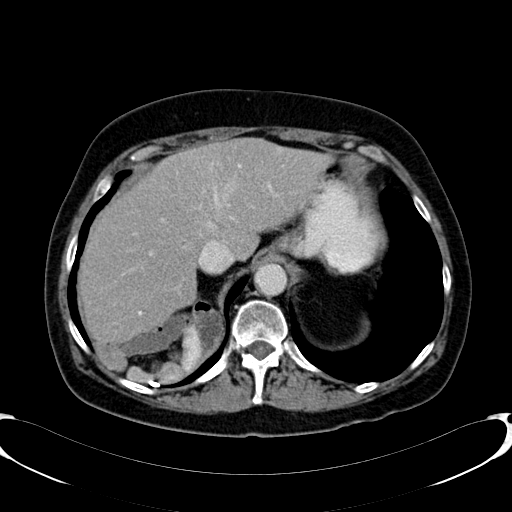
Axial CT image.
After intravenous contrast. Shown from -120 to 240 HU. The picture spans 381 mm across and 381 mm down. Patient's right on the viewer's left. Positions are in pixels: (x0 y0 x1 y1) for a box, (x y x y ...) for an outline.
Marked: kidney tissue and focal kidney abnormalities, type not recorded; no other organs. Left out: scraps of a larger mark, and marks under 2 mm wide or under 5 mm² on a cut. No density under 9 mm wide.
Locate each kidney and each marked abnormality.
This slice is less than 3 cm above the level of the kidney and shows no kidney.